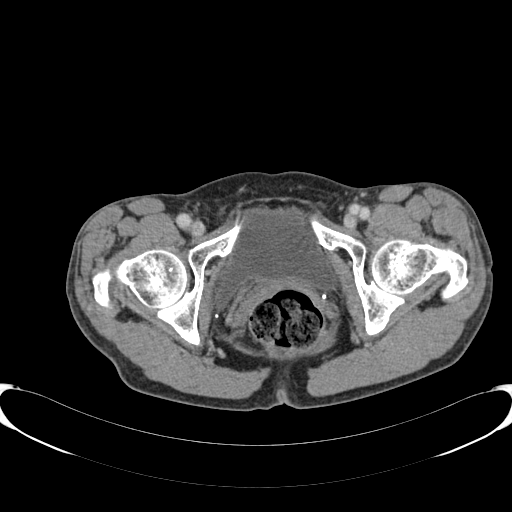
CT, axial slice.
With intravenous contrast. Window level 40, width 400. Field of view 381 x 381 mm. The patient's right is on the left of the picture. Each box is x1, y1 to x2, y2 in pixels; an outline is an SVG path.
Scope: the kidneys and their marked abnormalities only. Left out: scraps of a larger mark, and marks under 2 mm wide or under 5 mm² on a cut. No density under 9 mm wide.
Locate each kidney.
This slice is roughly 14 cm below the level of the kidneys and shows no kidney.
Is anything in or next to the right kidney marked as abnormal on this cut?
No.
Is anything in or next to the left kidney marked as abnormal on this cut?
No.